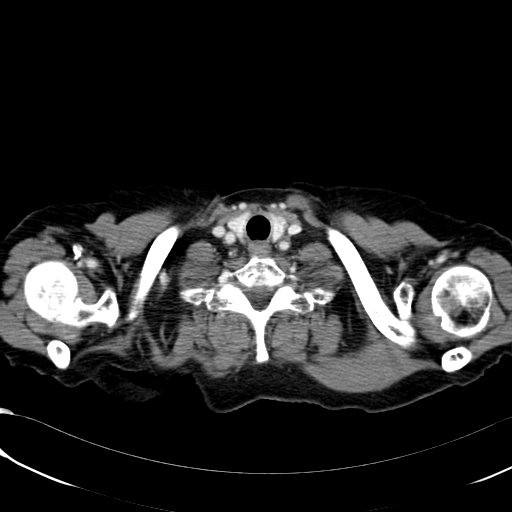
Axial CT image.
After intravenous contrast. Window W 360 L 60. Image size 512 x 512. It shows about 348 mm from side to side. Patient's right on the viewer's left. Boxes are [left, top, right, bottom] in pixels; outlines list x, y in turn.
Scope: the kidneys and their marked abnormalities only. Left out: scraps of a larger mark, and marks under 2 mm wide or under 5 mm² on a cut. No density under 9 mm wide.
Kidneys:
The slice lies above the level of the kidneys, by roughly 27 cm; no kidney tissue is cut.